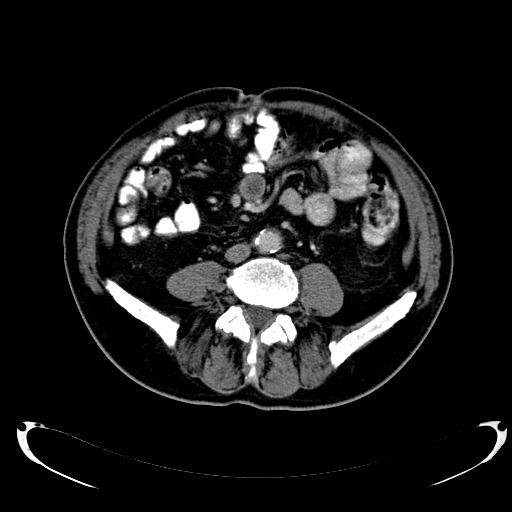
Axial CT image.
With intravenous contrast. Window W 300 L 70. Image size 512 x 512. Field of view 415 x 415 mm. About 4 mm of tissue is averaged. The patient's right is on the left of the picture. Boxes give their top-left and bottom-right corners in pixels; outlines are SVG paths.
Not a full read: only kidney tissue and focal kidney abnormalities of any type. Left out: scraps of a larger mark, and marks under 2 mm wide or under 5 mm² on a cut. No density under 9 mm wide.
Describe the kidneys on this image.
This slice is less than 3 cm below the level of the kidneys and shows no kidney.